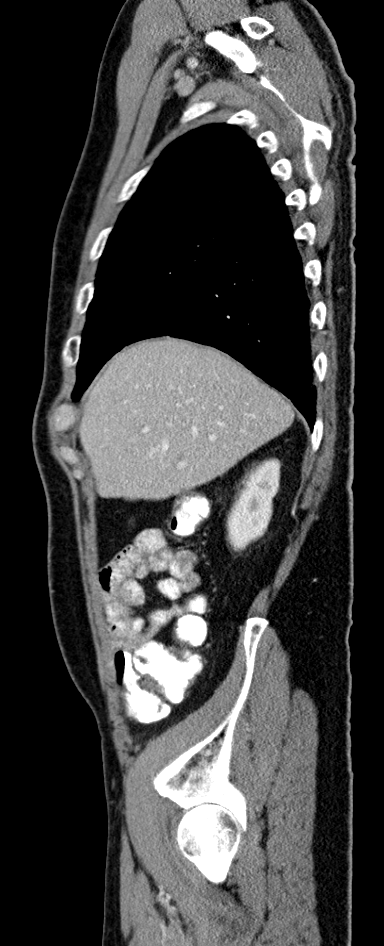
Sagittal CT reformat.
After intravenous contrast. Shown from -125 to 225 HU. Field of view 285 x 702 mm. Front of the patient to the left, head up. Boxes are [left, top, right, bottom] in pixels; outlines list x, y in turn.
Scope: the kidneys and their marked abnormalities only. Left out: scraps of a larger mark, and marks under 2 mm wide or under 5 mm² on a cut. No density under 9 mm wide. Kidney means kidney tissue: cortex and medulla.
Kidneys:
Right kidney tissue: [227, 458, 282, 551].
The right kidney shows no marked lesion here.